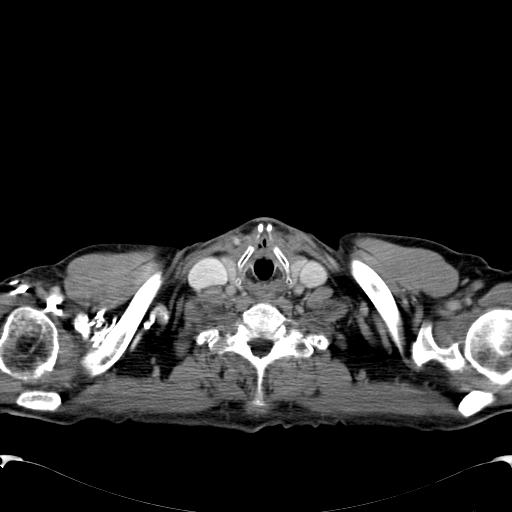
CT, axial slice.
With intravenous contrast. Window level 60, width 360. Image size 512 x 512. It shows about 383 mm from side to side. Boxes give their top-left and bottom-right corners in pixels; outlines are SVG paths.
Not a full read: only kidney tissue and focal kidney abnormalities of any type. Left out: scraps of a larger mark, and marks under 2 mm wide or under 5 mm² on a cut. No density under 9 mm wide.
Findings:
This slice is about 27 cm above the level of the kidneys and shows no kidney.